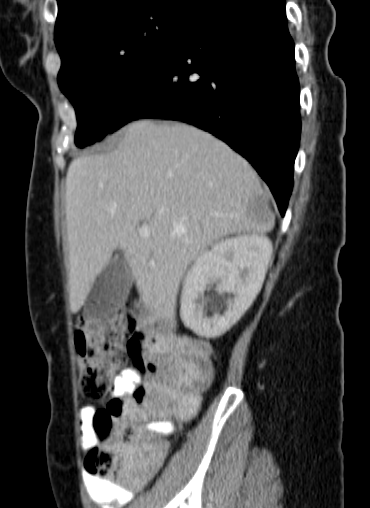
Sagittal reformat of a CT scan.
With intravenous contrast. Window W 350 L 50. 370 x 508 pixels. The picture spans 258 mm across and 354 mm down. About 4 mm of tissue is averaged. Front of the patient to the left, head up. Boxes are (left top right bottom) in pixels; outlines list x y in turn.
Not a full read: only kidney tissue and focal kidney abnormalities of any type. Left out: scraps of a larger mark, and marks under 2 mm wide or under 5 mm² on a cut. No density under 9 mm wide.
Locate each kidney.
The right renal parenchyma is at (178 232 274 340).
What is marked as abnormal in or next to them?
No focal abnormality is marked in the right kidney on this image.